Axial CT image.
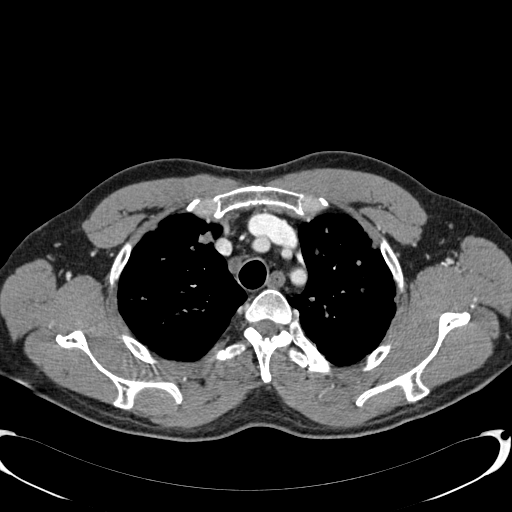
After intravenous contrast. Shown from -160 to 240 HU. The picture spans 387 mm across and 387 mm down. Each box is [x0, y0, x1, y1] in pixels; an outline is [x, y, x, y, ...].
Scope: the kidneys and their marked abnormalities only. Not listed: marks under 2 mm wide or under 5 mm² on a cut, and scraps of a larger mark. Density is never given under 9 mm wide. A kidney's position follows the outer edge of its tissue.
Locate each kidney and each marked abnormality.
The slice lies above the level of the kidney, by roughly 20 cm; no kidney tissue is cut.